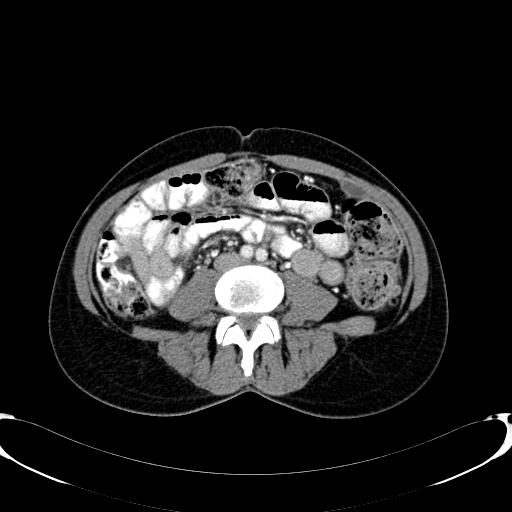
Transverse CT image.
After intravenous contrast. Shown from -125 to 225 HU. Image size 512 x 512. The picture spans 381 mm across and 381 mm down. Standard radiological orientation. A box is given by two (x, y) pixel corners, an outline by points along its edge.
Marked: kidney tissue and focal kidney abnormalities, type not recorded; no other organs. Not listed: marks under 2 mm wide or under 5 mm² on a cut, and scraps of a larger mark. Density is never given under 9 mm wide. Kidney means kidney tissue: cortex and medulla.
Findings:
The slice lies below the level of the kidneys, by less than 3 cm; no kidney tissue is cut.